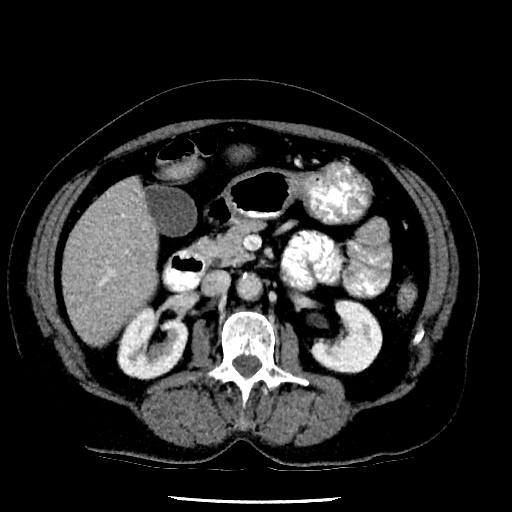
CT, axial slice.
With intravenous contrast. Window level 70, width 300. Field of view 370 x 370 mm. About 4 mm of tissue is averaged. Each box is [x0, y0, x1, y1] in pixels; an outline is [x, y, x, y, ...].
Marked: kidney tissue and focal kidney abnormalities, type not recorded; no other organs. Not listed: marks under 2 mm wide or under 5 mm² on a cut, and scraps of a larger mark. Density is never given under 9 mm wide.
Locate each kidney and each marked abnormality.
Right kidney [117, 307, 189, 381]. Left kidney [310, 300, 384, 373], at the level of its middle third.
No focal abnormality is recorded in either kidney on this cut.